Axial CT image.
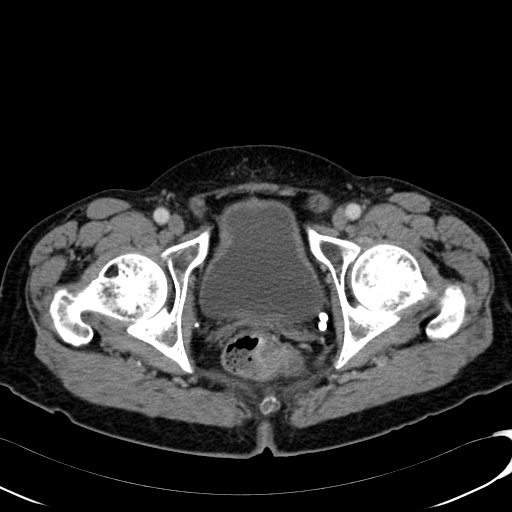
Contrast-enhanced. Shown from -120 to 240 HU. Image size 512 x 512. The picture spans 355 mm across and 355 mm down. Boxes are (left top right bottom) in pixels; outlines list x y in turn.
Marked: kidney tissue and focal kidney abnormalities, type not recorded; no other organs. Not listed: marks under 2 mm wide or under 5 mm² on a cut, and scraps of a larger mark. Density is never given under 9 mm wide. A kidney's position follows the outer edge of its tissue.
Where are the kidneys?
No kidney is on this slice, which lies roughly 17 cm below the level of the kidneys.
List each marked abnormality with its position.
None.